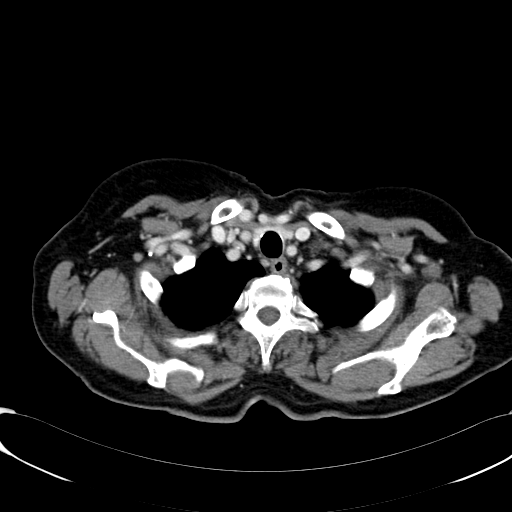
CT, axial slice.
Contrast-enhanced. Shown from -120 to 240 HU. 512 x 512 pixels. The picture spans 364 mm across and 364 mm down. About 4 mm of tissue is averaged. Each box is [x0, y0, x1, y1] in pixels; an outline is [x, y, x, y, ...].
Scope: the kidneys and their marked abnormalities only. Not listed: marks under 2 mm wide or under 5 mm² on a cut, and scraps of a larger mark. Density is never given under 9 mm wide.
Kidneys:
No kidney is on this slice, which lies roughly 27 cm above the level of the kidneys.